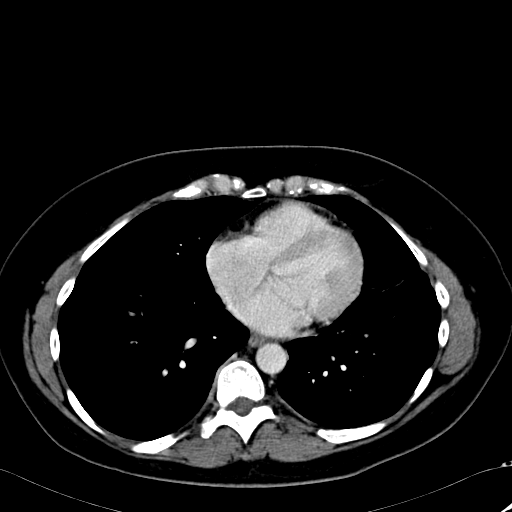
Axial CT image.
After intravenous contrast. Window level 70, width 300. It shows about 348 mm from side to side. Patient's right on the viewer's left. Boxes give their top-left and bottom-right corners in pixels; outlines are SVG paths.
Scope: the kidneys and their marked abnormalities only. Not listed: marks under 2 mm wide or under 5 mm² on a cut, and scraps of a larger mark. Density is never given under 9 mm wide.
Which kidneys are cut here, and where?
No kidney is on this slice, which lies about 8 cm above the level of the kidneys.
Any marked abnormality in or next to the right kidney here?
No.
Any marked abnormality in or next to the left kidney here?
No.